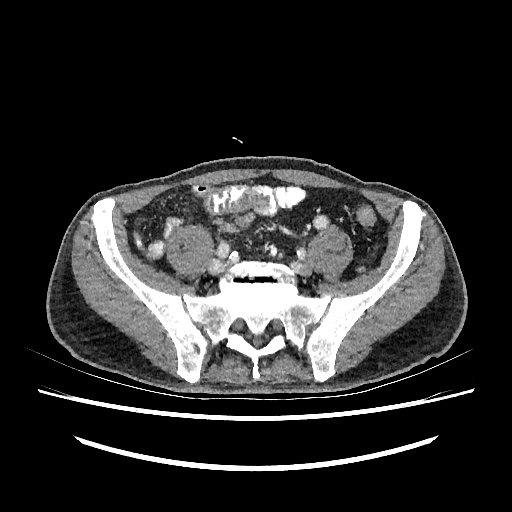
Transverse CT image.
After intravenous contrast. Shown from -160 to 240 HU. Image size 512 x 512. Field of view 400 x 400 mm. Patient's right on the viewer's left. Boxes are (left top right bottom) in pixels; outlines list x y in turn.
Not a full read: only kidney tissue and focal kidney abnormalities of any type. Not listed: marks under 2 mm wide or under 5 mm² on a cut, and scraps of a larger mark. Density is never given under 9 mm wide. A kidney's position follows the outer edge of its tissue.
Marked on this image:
The slice lies below the level of the kidneys, by about 8 cm; no kidney tissue is cut.